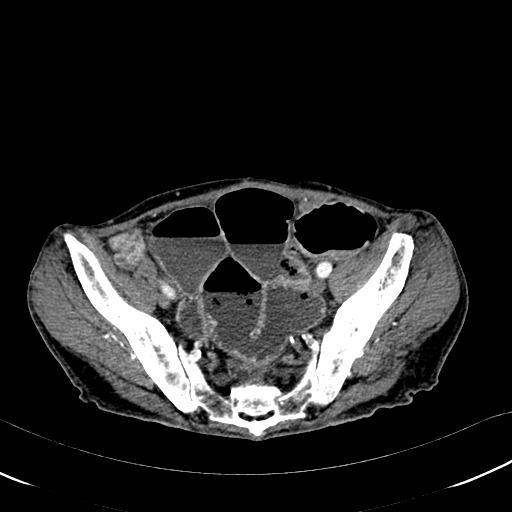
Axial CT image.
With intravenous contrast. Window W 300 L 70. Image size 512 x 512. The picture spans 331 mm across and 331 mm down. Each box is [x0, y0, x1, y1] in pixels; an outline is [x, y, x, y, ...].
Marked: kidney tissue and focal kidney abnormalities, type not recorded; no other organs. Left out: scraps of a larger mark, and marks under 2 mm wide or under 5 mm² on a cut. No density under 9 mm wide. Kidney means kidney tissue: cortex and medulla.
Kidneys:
This slice is roughly 13 cm below the level of the kidneys and shows no kidney.